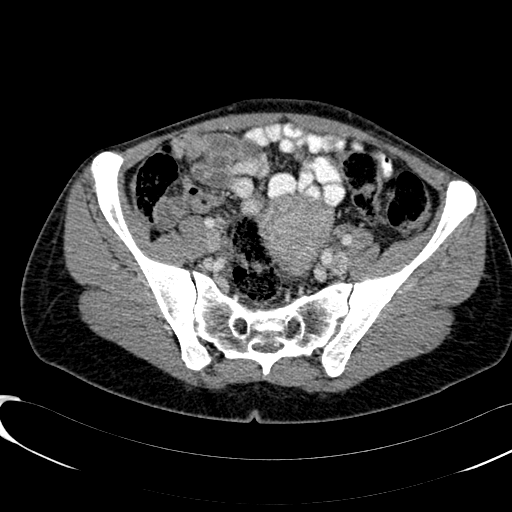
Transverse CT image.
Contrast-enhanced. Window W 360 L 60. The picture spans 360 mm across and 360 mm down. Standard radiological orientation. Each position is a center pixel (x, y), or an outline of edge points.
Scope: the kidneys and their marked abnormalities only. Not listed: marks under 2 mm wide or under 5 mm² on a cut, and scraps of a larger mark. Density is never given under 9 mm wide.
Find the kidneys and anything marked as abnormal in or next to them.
No kidney is on this slice, which lies about 8 cm below the level of the kidneys.